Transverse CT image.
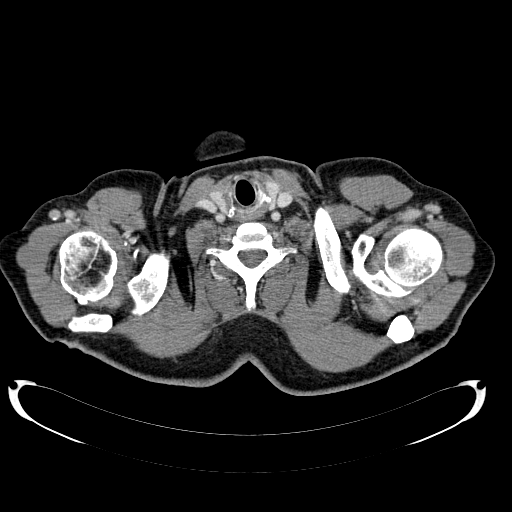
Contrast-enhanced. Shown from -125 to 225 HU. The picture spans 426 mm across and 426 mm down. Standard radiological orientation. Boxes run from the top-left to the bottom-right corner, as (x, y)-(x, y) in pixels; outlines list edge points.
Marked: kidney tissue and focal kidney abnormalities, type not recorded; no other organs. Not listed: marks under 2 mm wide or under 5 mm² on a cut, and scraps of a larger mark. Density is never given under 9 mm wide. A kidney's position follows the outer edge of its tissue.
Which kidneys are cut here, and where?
No kidney is on this slice, which lies roughly 29 cm above the level of the kidneys.
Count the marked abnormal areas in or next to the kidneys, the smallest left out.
None.